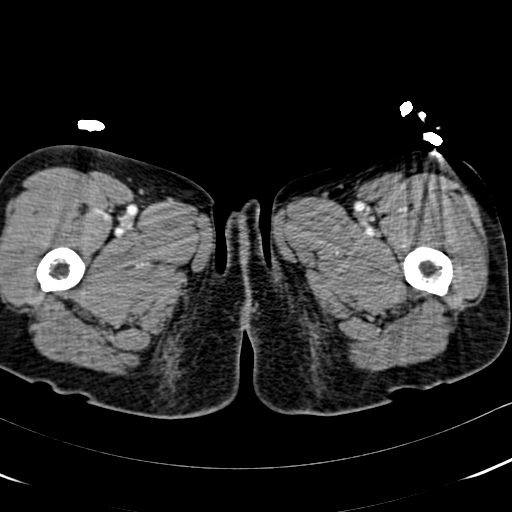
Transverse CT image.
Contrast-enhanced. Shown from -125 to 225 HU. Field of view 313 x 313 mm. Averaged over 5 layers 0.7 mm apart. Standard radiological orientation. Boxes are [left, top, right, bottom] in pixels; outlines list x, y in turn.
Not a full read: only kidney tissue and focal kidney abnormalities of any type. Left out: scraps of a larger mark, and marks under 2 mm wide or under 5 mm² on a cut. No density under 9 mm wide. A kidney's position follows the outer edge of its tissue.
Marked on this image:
This slice is about 25 cm below the level of the kidneys and shows no kidney.